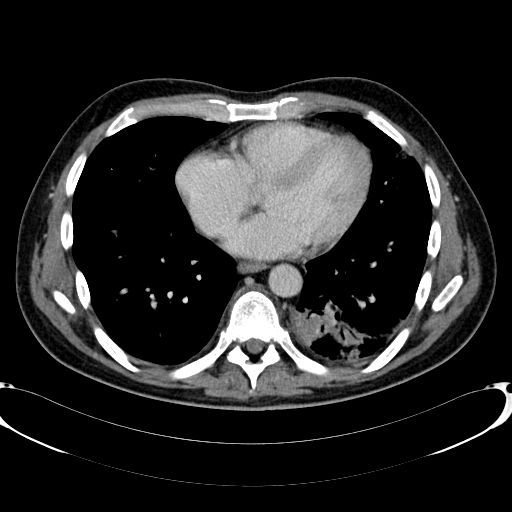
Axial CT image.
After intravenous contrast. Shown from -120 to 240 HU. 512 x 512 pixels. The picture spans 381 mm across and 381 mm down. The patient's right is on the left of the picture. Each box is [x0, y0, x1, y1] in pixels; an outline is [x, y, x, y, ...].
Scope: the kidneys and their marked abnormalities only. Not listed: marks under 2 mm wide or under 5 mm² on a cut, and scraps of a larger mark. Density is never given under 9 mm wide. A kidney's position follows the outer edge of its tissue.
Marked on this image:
This slice is about 8 cm above the level of the kidneys and shows no kidney.